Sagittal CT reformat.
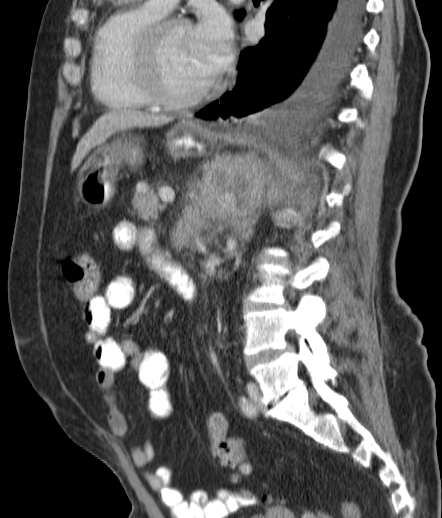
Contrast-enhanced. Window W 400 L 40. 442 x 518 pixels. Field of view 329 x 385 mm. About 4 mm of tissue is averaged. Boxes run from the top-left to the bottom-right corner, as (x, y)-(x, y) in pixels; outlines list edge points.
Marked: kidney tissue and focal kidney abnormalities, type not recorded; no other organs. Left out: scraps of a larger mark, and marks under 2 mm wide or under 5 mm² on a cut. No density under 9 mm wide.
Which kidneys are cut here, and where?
No left kidney tissue is outlined on this cut, only the mass.
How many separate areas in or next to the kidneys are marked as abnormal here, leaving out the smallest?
One.
Mass next to the left kidney, 8.6 x 4.5 cm, outline (217, 157) (235, 157) (237, 159) (241, 159) (243, 157) (256, 157) (264, 168) (261, 191) (253, 204) (245, 212) (240, 214) (236, 214) (229, 218) (219, 218) (211, 214) (202, 214) (199, 219) (199, 223) (191, 231) (187, 239) (181, 244) (173, 239) (176, 229) (176, 224) (180, 218) (193, 209) (195, 204) (200, 202) (199, 196) (201, 192) (202, 168); more likely adrenal than renal; mean about 65 HU.